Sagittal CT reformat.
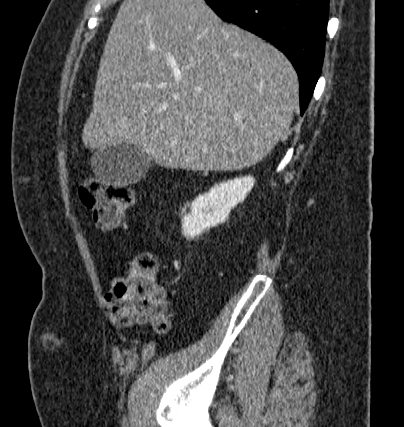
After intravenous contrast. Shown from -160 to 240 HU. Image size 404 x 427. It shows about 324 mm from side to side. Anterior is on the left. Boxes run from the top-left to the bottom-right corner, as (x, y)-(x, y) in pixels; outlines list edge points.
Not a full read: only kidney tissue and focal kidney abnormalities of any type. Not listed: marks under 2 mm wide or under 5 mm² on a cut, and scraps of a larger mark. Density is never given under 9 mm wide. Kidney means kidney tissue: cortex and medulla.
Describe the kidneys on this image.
Right kidney (180, 176)-(258, 241).
No focal abnormality is marked in the right kidney on this image.